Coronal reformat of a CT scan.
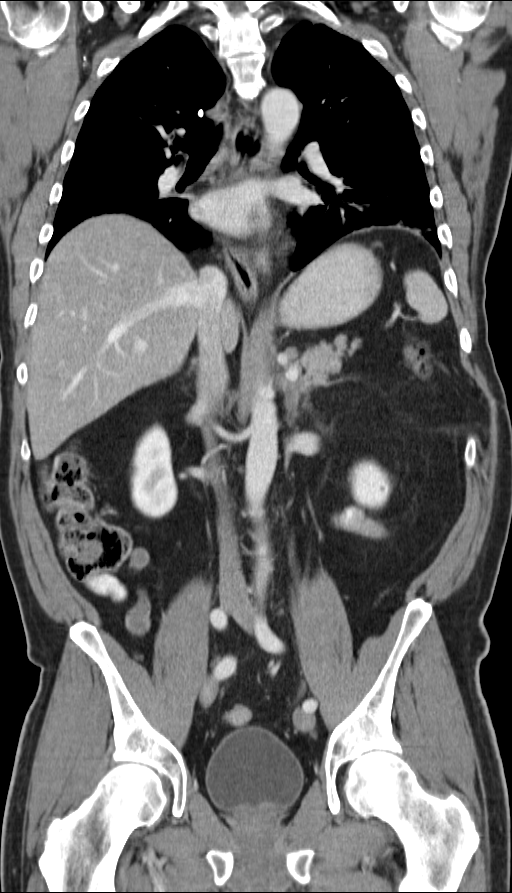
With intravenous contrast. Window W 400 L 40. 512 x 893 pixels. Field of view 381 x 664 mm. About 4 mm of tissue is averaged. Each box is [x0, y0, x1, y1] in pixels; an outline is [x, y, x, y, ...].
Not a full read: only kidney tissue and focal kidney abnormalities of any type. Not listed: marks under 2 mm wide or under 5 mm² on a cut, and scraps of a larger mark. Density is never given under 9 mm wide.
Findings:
Right kidney tissue: outline [156, 427, 164, 430, 168, 438, 169, 447, 171, 451, 173, 476, 178, 489, 178, 495, 176, 502, 170, 512, 161, 518, 151, 518, 149, 516, 144, 515, 133, 502, 132, 478, 134, 471, 133, 460, 137, 446, 142, 438, 145, 436, 145, 434]. Left kidney tissue: outline [360, 462, 374, 462, 378, 464, 386, 472, 388, 476, 391, 484, 390, 495, 386, 503, 381, 508, 366, 508, 358, 504, 352, 495, 351, 481, 349, 478, 352, 469, 356, 464].
- The left kidney has a focal lesion of 6 x 5 mm, lateral part, at [379, 485, 387, 493].
No focal abnormality is marked in the right kidney on this image.